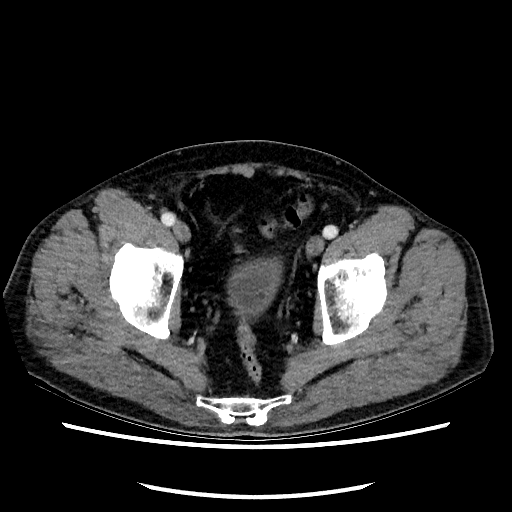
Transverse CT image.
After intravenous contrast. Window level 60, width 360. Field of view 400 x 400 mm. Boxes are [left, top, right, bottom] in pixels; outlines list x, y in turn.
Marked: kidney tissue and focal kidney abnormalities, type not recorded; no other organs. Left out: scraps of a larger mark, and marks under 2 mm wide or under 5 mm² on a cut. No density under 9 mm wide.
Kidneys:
The slice lies below the level of the kidneys, by about 15 cm; no kidney tissue is cut.